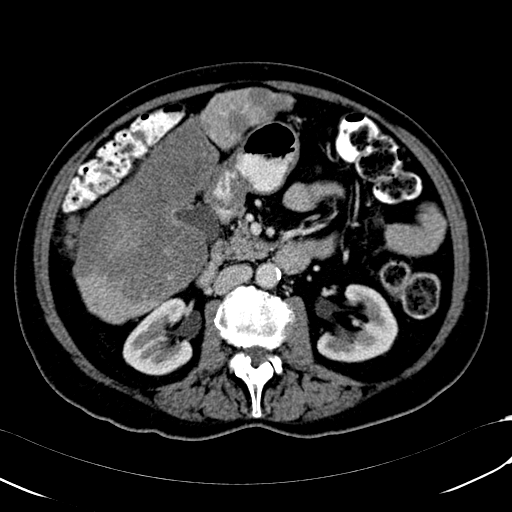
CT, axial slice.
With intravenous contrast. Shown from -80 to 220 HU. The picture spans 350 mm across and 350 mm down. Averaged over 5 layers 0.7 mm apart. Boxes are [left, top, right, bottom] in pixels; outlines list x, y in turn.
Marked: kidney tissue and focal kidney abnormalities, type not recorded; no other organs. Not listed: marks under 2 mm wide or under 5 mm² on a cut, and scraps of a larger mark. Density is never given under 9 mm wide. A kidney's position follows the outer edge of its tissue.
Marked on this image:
Right kidney tissue: [121, 297, 195, 376], cut through its mid portion. The left renal parenchyma is at [315, 282, 400, 364], cut through its mid portion.
No abnormality is recorded in either kidney on this cut.